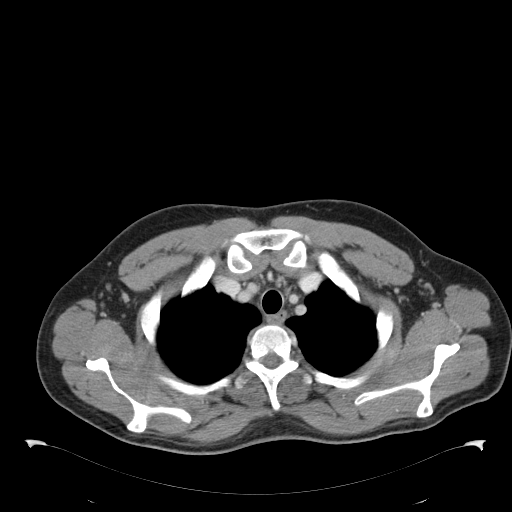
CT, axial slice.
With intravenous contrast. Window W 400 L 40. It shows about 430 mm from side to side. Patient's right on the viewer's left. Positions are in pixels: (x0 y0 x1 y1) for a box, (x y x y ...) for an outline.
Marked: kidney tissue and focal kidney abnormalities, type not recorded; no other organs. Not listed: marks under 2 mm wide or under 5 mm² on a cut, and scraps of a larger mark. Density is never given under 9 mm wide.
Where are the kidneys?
The slice lies above the level of the kidneys, by about 24 cm; no kidney tissue is cut.
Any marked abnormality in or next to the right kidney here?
No.
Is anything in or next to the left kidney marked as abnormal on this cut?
No.